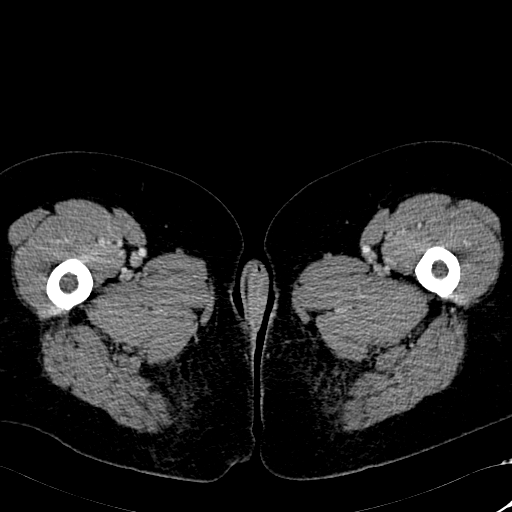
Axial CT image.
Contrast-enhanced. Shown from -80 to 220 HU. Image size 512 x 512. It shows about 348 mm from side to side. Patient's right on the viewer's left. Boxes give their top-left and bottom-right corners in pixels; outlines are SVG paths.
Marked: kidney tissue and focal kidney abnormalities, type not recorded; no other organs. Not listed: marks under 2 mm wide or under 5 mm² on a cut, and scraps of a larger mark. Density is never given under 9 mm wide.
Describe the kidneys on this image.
The slice lies below the level of the kidneys, by roughly 22 cm; no kidney tissue is cut.